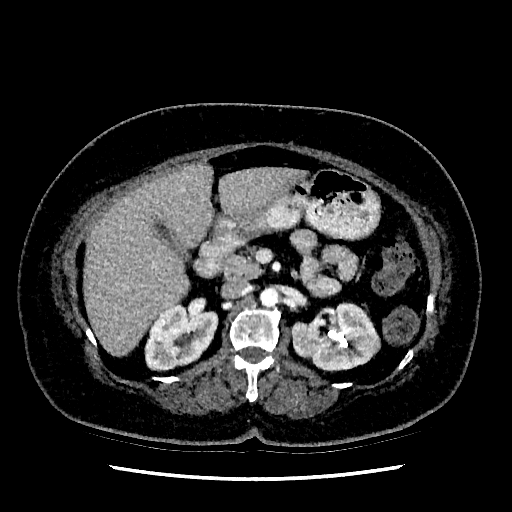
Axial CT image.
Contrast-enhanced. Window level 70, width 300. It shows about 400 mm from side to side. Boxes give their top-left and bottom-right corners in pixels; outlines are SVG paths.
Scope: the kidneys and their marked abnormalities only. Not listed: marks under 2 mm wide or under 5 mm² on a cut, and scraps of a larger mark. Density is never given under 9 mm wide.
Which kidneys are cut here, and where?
Right kidney tissue: outline M179 305L186 308V313L188 316L196 315H197L194 313L200 312H214L218 316V326L216 328L214 337L212 338L209 346L197 360L190 362L187 365L173 367L170 370H152L147 365L146 362V343L148 337L150 336L151 328L154 325L155 321L164 311L170 307Z. Left kidney tissue: outline M340 303H353L354 305L362 308L365 311V313L371 320L372 324L374 325L376 333L378 334L380 347L378 352L364 365H359L347 370L330 371L320 369L312 362L310 358L302 357L294 348L293 325L296 323H312L313 326L317 325V328L319 329L321 336L337 348L335 349H336H350L353 347V341L351 335L349 343L348 334L340 326L337 317V307Z.
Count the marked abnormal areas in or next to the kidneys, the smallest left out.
None.
No focal abnormality is marked in either kidney on this image.